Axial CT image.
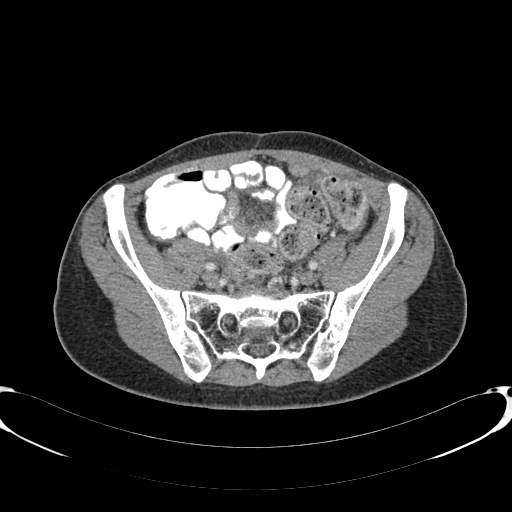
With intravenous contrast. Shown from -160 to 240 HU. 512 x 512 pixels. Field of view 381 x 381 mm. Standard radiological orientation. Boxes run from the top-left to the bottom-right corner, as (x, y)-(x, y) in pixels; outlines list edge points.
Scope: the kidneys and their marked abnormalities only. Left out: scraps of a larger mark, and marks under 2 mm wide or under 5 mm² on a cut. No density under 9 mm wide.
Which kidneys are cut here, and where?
No kidney is on this slice, which lies roughly 7 cm below the level of the kidneys.
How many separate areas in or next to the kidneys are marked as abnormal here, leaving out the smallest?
None.